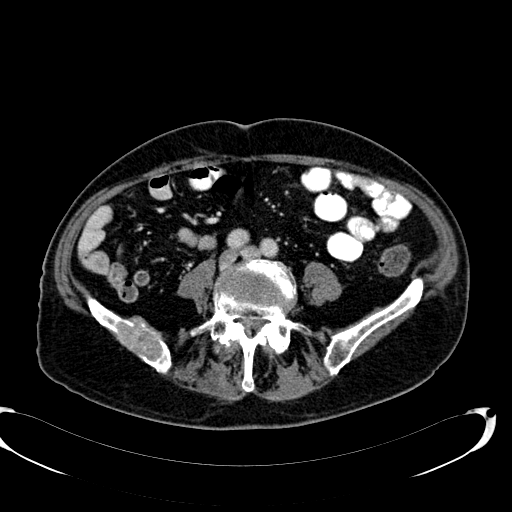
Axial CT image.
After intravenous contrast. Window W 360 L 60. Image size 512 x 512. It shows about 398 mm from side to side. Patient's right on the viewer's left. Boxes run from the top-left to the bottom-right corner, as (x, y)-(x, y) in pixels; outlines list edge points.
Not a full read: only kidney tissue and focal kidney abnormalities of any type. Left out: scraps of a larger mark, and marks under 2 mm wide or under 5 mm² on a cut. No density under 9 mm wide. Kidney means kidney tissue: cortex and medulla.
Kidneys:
The slice lies below the level of the kidneys, by roughly 5 cm; no kidney tissue is cut.